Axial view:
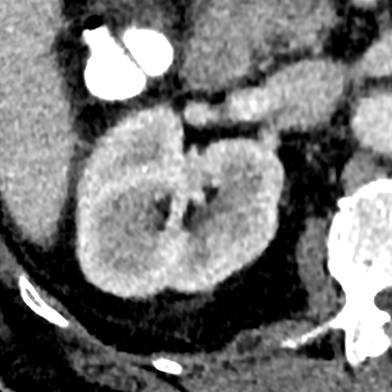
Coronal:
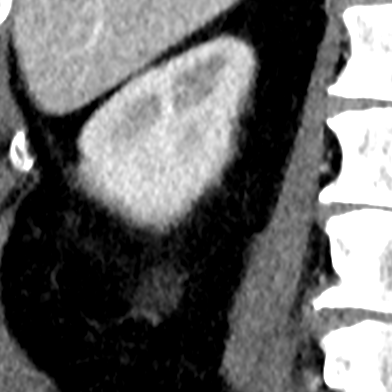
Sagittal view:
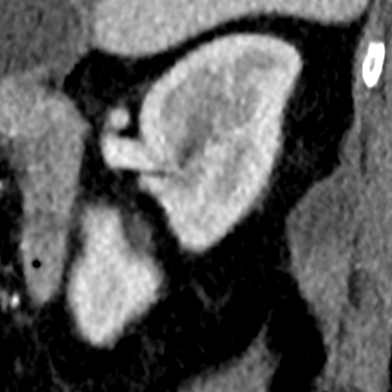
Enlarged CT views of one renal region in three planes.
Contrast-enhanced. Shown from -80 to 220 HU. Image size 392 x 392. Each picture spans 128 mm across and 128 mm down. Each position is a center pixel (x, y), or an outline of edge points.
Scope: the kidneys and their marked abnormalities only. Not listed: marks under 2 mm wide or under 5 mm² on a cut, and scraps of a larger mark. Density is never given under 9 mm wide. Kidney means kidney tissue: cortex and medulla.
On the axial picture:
Right kidney tissue: outline (159, 107) (171, 108) (175, 112) (177, 126) (181, 129) (181, 141) (185, 154) (203, 152) (209, 149) (211, 145) (232, 139) (246, 139) (252, 143) (270, 144) (270, 148) (281, 161) (281, 169) (285, 171) (285, 189) (281, 193) (279, 208) (279, 228) (275, 231) (272, 241) (268, 243) (266, 249) (261, 252) (251, 264) (246, 265) (242, 271) (232, 273) (222, 284) (218, 284) (215, 289) (210, 292) (175, 292) (169, 290) (160, 294) (146, 295) (143, 298) (123, 297) (106, 292) (102, 290) (100, 286) (92, 284) (82, 267) (80, 257) (80, 186) (82, 184) (82, 173) (84, 171) (84, 165) (88, 162) (97, 145) (101, 143) (101, 139) (106, 132) (115, 127) (116, 124) (121, 123) (127, 115) (132, 114) (136, 110).
No focal abnormality is marked in the right kidney on this image.
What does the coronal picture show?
Right kidney tissue: outline (221, 33) (229, 33) (243, 39) (251, 49) (254, 57) (254, 75) (236, 126) (236, 132) (233, 137) (232, 155) (218, 179) (174, 221) (159, 223) (134, 218) (124, 210) (107, 202) (84, 176) (81, 163) (82, 152) (80, 148) (80, 140) (84, 129) (96, 112) (125, 86) (141, 75) (160, 68) (168, 61) (178, 57) (185, 50) (202, 44) (209, 38).
No focal abnormality is recorded in the right kidney on this cut.
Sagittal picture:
Right kidney tissue: in two parts, outline (90, 211) (104, 211) (108, 215) (115, 217) (120, 222) (124, 237) (133, 249) (149, 257) (158, 274) (158, 292) (146, 307) (132, 318) (121, 335) (108, 344) (95, 344) (86, 338) (80, 328) (79, 319) (74, 306) (73, 288) (75, 277) (88, 250) (88, 237) (84, 230) (84, 218) and outline (255, 30) (272, 32) (282, 38) (295, 50) (299, 59) (299, 70) (295, 79) (293, 92) (284, 112) (280, 151) (274, 164) (270, 180) (258, 200) (257, 205) (221, 242) (206, 251) (194, 253) (180, 242) (160, 201) (160, 182) (168, 174) (168, 170) (144, 139) (141, 121) (145, 100) (153, 86) (179, 61) (187, 57) (193, 51) (208, 44) (216, 37) (231, 32).
No focal abnormality is recorded in the right kidney on this cut.